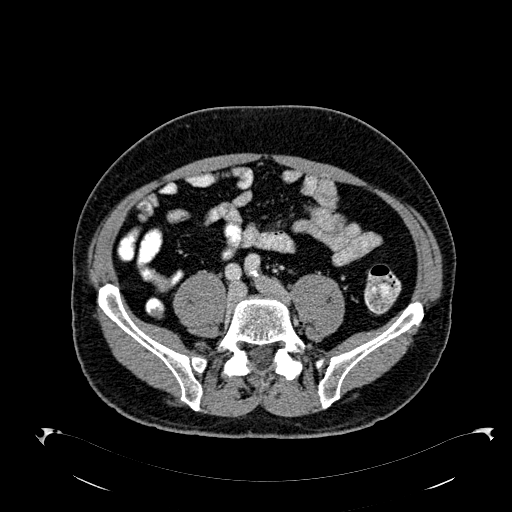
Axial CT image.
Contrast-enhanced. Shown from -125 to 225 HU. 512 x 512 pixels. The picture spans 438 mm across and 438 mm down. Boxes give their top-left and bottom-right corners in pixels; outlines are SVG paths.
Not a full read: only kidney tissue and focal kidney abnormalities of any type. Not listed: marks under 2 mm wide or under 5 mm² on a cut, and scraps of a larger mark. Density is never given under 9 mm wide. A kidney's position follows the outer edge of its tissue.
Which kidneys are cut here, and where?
The slice lies below the level of the kidneys, by about 4 cm; no kidney tissue is cut.
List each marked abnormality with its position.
None.